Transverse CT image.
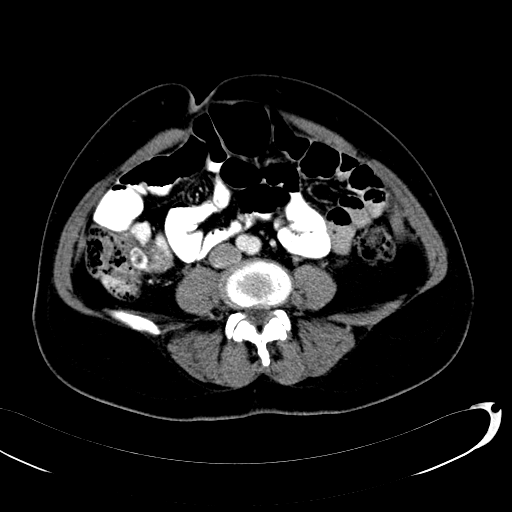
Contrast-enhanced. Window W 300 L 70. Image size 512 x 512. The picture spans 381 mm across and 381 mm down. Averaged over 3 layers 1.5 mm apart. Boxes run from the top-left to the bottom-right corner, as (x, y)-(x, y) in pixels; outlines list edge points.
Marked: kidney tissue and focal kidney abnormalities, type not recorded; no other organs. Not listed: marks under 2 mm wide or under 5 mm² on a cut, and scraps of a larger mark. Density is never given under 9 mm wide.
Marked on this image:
The slice lies below the level of the kidneys, by less than 3 cm; no kidney tissue is cut.